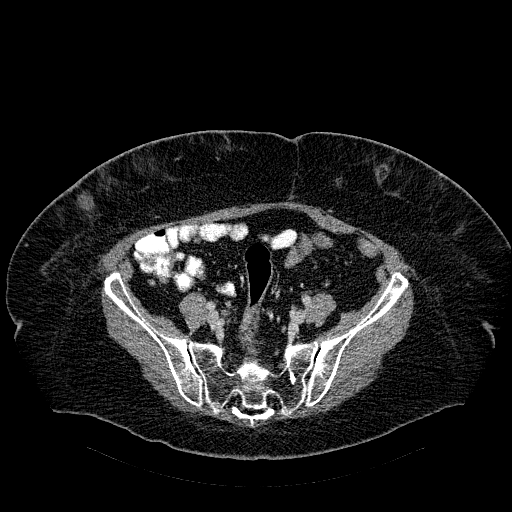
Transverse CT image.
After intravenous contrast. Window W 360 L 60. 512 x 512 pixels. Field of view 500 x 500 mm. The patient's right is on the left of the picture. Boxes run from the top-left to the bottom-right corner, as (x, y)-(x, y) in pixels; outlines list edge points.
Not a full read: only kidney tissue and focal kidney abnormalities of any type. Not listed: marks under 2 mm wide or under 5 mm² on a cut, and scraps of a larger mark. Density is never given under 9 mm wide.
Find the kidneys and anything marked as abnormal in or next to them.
No kidney is on this slice, which lies about 11 cm below the level of the kidneys.